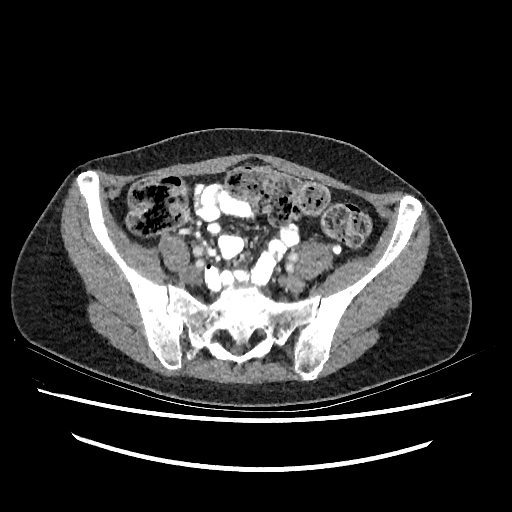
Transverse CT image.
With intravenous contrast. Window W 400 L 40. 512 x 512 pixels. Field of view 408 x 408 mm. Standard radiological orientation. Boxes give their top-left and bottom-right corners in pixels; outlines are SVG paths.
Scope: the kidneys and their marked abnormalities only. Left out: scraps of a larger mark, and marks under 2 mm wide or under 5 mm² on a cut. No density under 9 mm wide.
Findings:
No kidney is on this slice, which lies roughly 9 cm below the level of the kidneys.